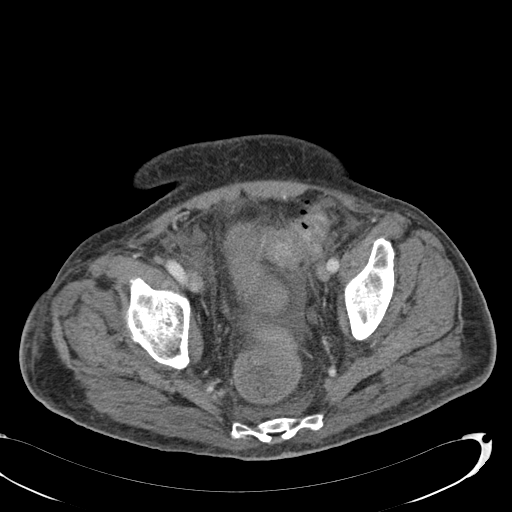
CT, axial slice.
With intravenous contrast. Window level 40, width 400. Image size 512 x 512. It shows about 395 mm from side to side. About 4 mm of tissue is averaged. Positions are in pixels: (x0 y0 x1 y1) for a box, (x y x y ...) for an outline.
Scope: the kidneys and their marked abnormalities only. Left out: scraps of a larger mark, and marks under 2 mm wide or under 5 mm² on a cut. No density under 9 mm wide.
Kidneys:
No kidney is on this slice, which lies roughly 9 cm below the level of the kidneys.